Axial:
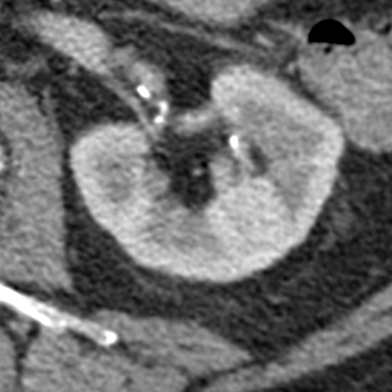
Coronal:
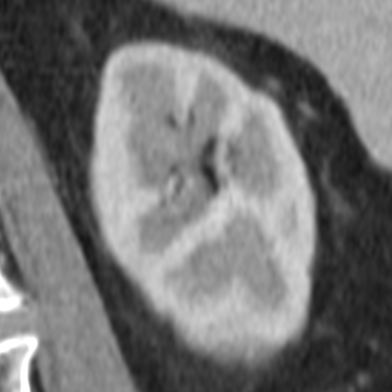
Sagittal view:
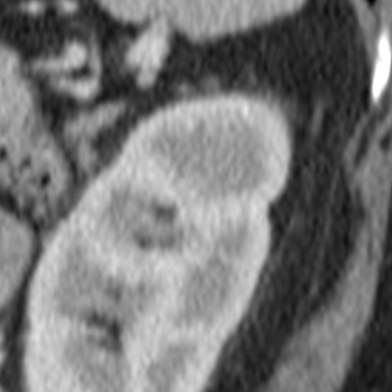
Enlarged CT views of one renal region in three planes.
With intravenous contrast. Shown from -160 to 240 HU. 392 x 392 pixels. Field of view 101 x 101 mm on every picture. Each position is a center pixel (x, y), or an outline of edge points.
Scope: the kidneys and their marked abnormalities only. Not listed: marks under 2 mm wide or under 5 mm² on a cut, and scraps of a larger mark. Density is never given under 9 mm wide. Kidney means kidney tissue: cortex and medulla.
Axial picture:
Left kidney tissue: outline (225, 62) (254, 65) (260, 68) (262, 73) (278, 77) (283, 85) (288, 85) (297, 91) (302, 99) (308, 99) (310, 104) (315, 108) (320, 108) (325, 116) (332, 117) (338, 126) (343, 128) (343, 156) (338, 158) (338, 169) (335, 172) (332, 195) (324, 201) (321, 214) (315, 218) (309, 235) (285, 259) (276, 265) (271, 265) (269, 270) (252, 273) (248, 276) (235, 276) (231, 282) (208, 282) (204, 276) (182, 276) (178, 273) (153, 270) (150, 265) (136, 262) (121, 250) (112, 232) (99, 227) (92, 212) (87, 210) (84, 204) (81, 187) (75, 183) (72, 148) (84, 131) (101, 128) (105, 122) (137, 122) (138, 126) (146, 131) (152, 140) (152, 158) (158, 163) (158, 171) (166, 177) (167, 192) (177, 199) (179, 204) (194, 210) (210, 205) (213, 199) (223, 192) (224, 188) (236, 185) (247, 174) (254, 173) (261, 168) (261, 156) (255, 147) (246, 145) (243, 150) (236, 150) (233, 142) (235, 135) (215, 115) (207, 100) (212, 97) (212, 75) (215, 72) (215, 66).
The left kidney shows no marked focal lesion here.
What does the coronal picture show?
Left kidney tissue: outline (135, 40) (161, 40) (173, 45) (186, 45) (216, 57) (226, 66) (234, 69) (255, 89) (269, 93) (286, 117) (300, 149) (304, 168) (311, 184) (315, 210) (315, 251) (310, 304) (306, 320) (300, 333) (286, 346) (275, 352) (237, 352) (228, 347) (206, 347) (194, 344) (163, 314) (152, 307) (103, 239) (93, 195) (97, 102) (107, 58) (118, 45).
The left kidney shows no marked focal lesion here.
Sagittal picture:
Left kidney tissue: outline (209, 92) (258, 93) (280, 105) (289, 118) (292, 147) (290, 170) (270, 213) (271, 246) (265, 257) (259, 286) (254, 292) (250, 307) (236, 333) (222, 350) (204, 391) (24, 391) (23, 345) (26, 333) (27, 302) (34, 268) (52, 233) (75, 207) (87, 187) (117, 156) (132, 130) (147, 115) (154, 113) (167, 103) (cut off by the picture's edge).
The left kidney shows no marked focal lesion here.